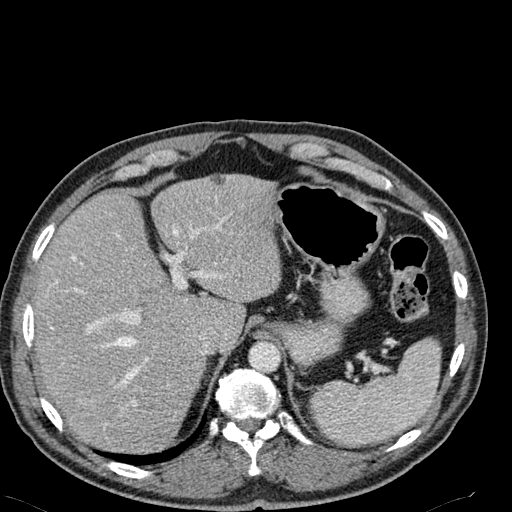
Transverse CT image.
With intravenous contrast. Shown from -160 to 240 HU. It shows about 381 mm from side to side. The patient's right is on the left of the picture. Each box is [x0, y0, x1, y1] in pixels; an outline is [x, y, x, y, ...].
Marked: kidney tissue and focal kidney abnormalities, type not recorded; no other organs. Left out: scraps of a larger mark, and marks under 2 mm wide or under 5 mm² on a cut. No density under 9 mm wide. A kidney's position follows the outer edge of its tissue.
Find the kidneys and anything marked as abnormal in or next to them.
This slice is about 3 cm above the level of the kidneys and shows no kidney.